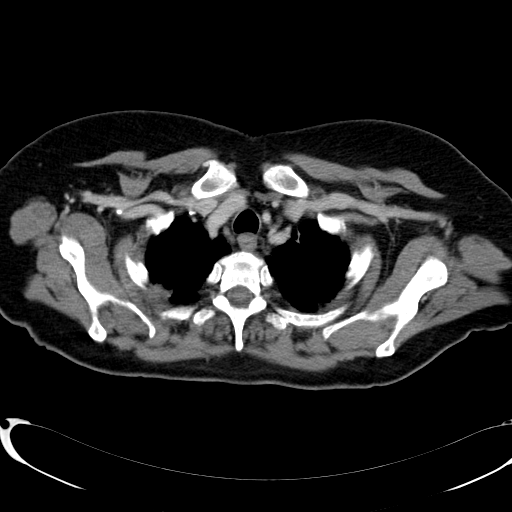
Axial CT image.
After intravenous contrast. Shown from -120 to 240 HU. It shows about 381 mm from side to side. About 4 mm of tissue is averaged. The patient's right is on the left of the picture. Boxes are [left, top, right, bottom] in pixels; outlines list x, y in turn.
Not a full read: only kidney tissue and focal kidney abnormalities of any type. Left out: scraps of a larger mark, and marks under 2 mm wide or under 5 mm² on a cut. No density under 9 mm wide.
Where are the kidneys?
The slice lies above the level of the kidneys, by about 23 cm; no kidney tissue is cut.
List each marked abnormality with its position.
None.